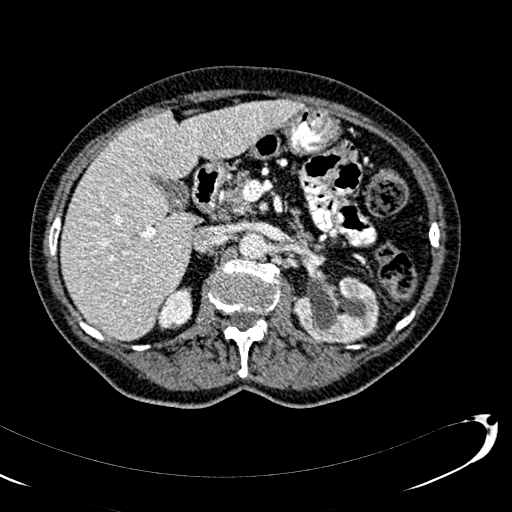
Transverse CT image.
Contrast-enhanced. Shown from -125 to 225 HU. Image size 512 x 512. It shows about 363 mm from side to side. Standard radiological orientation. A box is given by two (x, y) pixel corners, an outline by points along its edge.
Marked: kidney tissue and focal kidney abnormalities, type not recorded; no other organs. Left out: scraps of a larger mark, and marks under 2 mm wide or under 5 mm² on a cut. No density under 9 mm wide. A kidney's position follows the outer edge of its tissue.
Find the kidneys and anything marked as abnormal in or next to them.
The right renal parenchyma is at (157, 287)-(194, 329); the slice crosses its upper pole. Left kidney tissue: (293, 274)-(381, 345), at the level of its interpolar region.
The left kidney shows no marked focal lesion here.